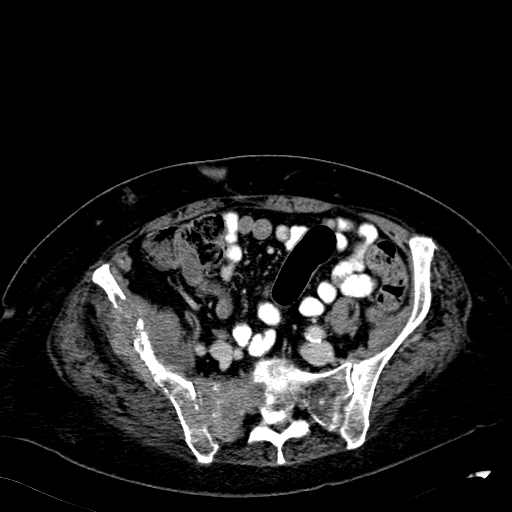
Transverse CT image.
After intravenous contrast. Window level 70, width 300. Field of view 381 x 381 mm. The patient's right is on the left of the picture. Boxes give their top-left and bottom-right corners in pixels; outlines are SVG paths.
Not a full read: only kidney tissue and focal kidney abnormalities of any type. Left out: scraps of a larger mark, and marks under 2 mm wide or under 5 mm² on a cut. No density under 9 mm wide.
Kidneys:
The slice lies below the level of the kidneys, by roughly 6 cm; no kidney tissue is cut.